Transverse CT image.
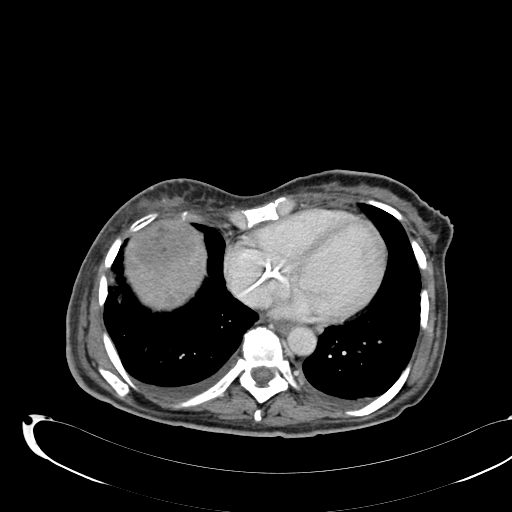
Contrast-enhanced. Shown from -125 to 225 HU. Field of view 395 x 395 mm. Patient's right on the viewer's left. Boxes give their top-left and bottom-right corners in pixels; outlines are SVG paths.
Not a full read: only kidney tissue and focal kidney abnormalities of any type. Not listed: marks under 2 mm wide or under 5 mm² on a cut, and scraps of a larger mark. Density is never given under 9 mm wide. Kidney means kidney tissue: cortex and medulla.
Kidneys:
The slice lies above the level of the kidneys, by about 6 cm; no kidney tissue is cut.